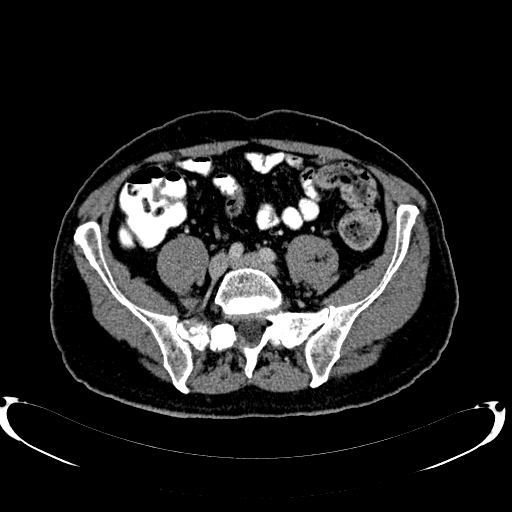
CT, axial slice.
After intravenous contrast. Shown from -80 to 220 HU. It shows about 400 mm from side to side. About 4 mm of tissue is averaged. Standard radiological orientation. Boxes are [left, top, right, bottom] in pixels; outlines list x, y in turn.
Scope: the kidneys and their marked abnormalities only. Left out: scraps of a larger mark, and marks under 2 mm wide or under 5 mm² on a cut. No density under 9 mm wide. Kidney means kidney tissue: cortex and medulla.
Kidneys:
No kidney is on this slice, which lies roughly 6 cm below the level of the kidneys.